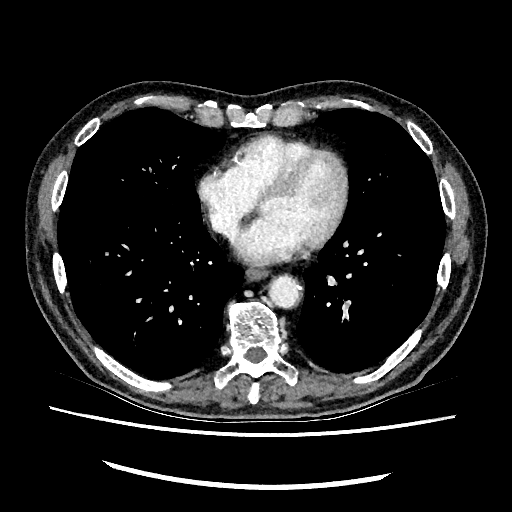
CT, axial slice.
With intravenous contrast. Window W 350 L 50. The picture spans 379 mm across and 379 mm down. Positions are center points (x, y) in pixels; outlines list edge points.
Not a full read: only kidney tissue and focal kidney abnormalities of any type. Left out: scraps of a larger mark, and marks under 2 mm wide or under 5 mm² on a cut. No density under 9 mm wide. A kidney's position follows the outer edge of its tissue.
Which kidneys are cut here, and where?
This slice is about 10 cm above the level of the kidneys and shows no kidney.
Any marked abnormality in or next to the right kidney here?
No.
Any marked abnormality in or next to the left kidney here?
No.